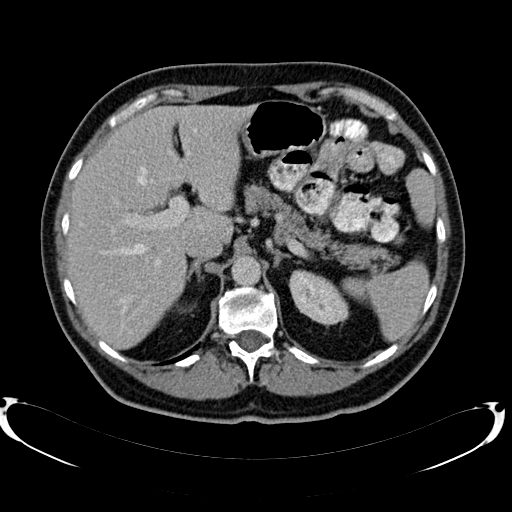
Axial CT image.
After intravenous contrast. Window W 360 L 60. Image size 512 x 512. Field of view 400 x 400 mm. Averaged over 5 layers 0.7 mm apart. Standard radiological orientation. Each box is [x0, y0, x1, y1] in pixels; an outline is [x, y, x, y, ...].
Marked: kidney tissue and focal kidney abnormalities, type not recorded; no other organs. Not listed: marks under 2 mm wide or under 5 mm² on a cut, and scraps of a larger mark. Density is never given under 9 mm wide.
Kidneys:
The right kidney ends at about this level. Left kidney tissue: outline [296, 271, 315, 274, 332, 283, 349, 308, 349, 314, 347, 317, 333, 325, 324, 325, 312, 320, 298, 310, 293, 300, 291, 286, 289, 283, 291, 281, 293, 273], cut through its upper third.
The left kidney shows no marked abnormality here.